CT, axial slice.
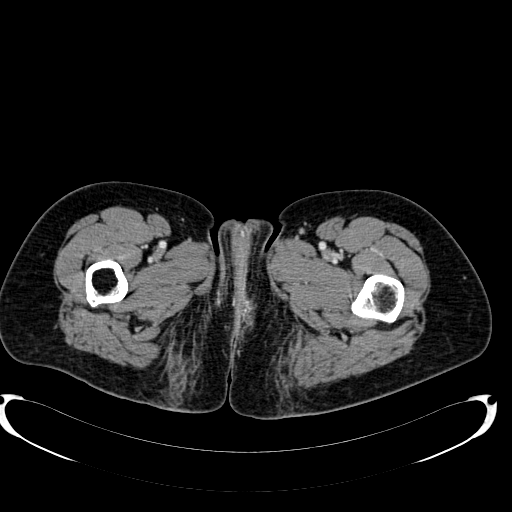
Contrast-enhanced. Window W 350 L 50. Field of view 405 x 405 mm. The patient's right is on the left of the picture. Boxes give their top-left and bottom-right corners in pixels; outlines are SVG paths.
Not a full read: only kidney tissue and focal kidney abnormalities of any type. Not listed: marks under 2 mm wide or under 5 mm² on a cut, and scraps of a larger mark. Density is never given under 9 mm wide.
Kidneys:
This slice is roughly 25 cm below the level of the kidney and shows no kidney.